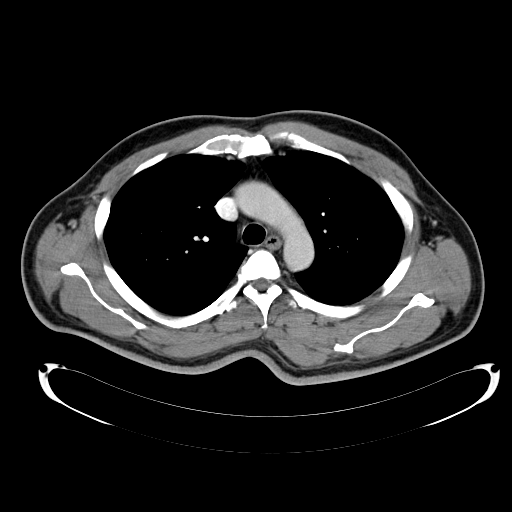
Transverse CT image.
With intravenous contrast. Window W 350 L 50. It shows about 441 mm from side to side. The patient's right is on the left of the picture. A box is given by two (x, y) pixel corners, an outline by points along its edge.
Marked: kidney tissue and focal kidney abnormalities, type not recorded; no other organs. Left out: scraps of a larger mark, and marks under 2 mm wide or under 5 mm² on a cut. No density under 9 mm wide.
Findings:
No kidney is on this slice, which lies about 17 cm above the level of the kidneys.